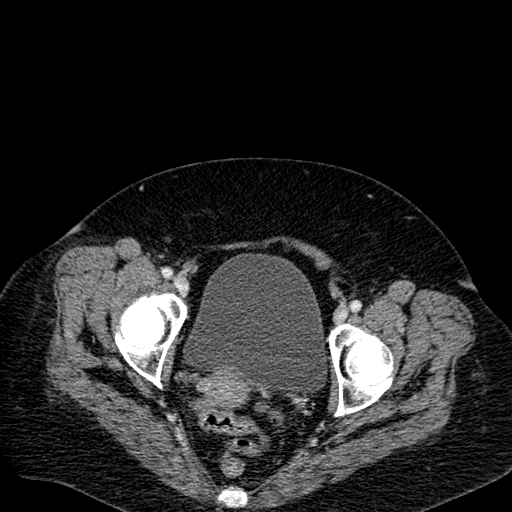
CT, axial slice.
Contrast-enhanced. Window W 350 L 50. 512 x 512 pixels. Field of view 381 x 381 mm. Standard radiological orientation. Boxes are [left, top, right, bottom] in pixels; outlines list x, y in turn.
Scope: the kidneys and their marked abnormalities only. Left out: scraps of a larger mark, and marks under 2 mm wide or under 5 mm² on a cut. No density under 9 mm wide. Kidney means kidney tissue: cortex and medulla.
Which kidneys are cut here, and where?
The slice lies below the level of the kidneys, by about 14 cm; no kidney tissue is cut.
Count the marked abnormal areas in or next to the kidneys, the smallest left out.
None.